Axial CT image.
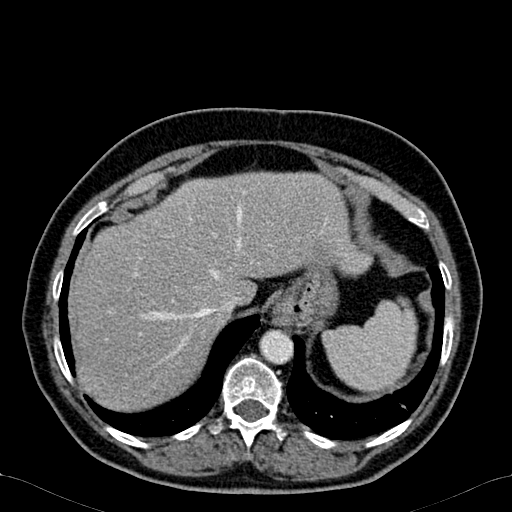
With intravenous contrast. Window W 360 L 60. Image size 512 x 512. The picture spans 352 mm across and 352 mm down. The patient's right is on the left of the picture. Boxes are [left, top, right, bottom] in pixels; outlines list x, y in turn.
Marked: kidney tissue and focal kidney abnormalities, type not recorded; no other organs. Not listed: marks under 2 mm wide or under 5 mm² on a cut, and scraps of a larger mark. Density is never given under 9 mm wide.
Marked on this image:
This slice is about 4 cm above the level of the kidney and shows no kidney.